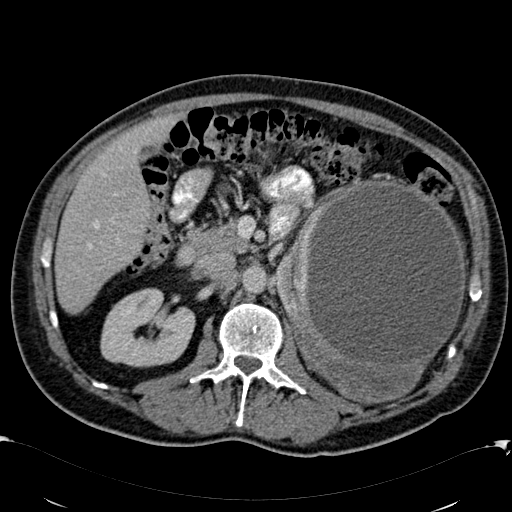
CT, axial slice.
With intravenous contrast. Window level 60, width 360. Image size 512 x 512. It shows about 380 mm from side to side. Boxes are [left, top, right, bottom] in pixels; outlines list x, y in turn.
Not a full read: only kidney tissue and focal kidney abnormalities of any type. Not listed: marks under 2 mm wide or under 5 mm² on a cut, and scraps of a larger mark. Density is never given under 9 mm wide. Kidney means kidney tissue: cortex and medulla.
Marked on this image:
Right kidney tissue: [99, 288, 197, 369]. Left kidney tissue: outline [328, 195, 330, 196, 319, 210, 316, 222, 308, 235, 306, 246, 306, 299, 309, 309, 318, 324, 325, 340, 330, 343, 336, 351, 345, 357, 356, 358, 372, 363, 384, 363, 390, 361, 403, 360, 434, 353, 433, 358, 412, 387, 400, 397, 389, 402, 363, 404, 355, 400, 349, 399, 341, 395, 342, 394, 327, 381, 312, 373, 303, 362, 297, 350, 285, 307, 285, 306, 283, 308, 282, 302, 278, 295, 276, 284, 278, 266, 279, 267, 283, 262, 287, 253, 289, 252, 289, 250, 298, 238, 305, 222, 312, 211].
The left kidney has an abnormality of 14.1 x 12.6 cm, outline [374, 179, 388, 180, 390, 182, 410, 186, 438, 202, 444, 210, 449, 213, 452, 225, 454, 225, 455, 231, 460, 238, 460, 242, 462, 243, 463, 247, 463, 261, 466, 269, 466, 286, 463, 305, 456, 321, 456, 324, 448, 339, 432, 354, 385, 363, 371, 363, 355, 358, 348, 358, 344, 357, 335, 351, 333, 347, 325, 341, 318, 325, 309, 310, 306, 300, 307, 237, 312, 226, 316, 221, 320, 207, 336, 190, 341, 187, 349, 184, 356, 184, 363, 180]; average density 15 HU, close to water in density.
The right kidney shows no marked abnormality here.